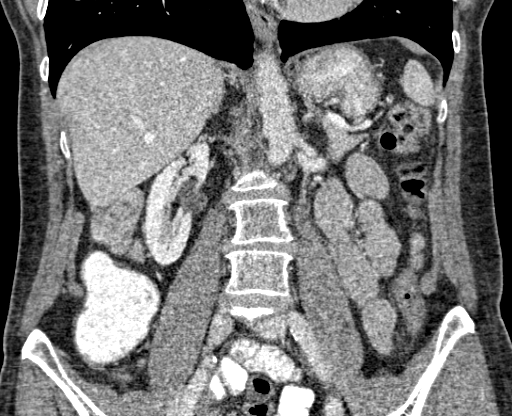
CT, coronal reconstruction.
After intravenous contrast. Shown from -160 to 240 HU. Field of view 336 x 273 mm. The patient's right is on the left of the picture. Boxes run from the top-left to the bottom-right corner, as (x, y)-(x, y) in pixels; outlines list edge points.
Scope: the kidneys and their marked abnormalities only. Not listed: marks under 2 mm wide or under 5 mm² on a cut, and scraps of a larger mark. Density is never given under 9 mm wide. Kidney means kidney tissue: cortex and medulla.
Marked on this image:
Right kidney tissue: (143, 139)-(211, 267). The left kidney is not seen on this cut.
No focal lesion is recorded in the right kidney on this cut.